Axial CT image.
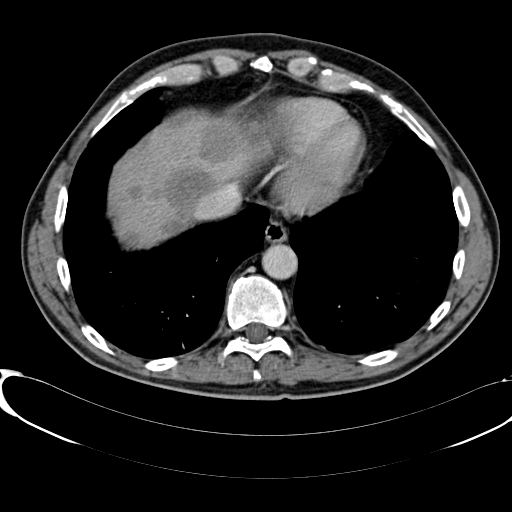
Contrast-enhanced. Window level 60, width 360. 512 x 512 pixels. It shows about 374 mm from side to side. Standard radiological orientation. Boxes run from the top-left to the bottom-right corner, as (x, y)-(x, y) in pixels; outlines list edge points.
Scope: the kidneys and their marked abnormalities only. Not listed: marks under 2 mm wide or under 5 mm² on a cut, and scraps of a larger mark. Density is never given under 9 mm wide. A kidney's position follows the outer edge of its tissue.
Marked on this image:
No kidney is on this slice, which lies roughly 5 cm above the level of the kidneys.